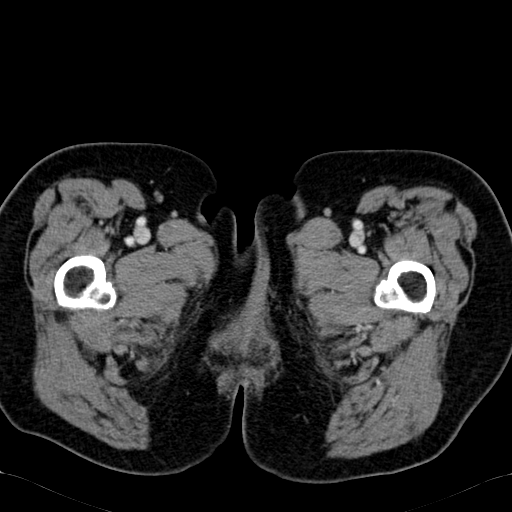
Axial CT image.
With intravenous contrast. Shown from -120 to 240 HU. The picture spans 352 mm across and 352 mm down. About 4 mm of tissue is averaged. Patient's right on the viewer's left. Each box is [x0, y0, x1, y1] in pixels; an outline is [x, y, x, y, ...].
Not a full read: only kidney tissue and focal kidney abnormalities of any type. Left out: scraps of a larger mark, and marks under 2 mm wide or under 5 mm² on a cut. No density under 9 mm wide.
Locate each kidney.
The slice lies below the level of the kidney, by roughly 23 cm; no kidney tissue is cut.
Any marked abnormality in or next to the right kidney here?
No.
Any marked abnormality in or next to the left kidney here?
No.